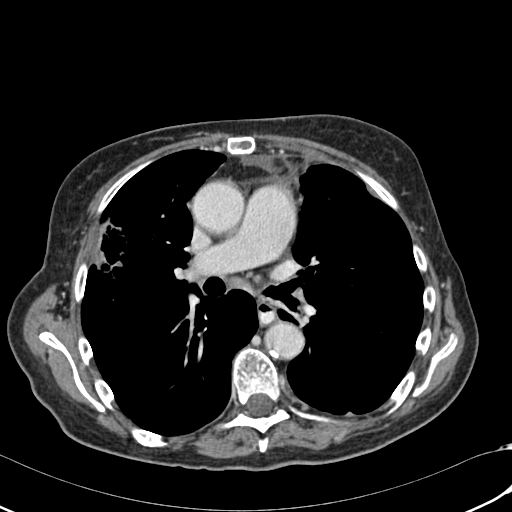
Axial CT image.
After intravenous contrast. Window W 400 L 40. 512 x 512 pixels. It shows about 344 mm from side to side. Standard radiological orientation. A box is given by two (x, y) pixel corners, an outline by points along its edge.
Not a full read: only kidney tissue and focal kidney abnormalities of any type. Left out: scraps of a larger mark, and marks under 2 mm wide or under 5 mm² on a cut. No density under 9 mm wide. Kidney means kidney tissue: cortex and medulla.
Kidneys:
No kidney is on this slice, which lies about 13 cm above the level of the kidneys.